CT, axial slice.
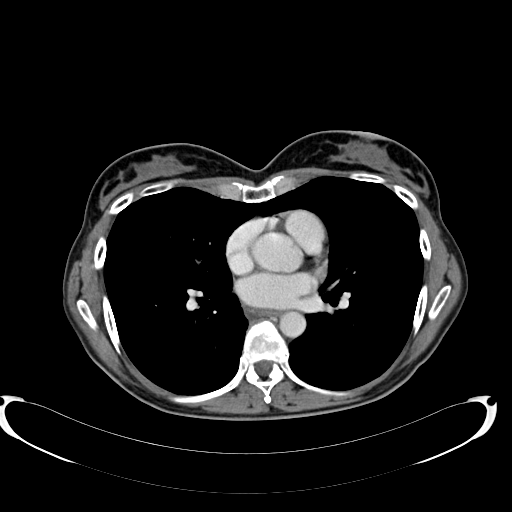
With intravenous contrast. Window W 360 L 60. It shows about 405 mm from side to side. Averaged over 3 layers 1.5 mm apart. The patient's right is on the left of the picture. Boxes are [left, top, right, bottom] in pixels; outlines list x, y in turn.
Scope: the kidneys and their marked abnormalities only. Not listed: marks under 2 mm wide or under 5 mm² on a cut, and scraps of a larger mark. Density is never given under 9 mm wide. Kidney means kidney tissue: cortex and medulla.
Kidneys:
The slice lies above the level of the kidney, by roughly 12 cm; no kidney tissue is cut.